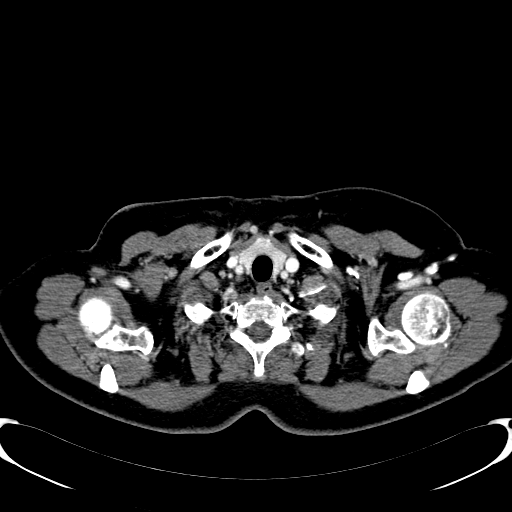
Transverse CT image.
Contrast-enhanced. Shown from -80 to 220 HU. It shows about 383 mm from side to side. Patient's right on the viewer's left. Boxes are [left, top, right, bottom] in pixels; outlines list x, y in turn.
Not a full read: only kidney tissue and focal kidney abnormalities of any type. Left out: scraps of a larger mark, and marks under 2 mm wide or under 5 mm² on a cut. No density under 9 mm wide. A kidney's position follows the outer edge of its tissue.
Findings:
This slice is about 26 cm above the level of the kidneys and shows no kidney.